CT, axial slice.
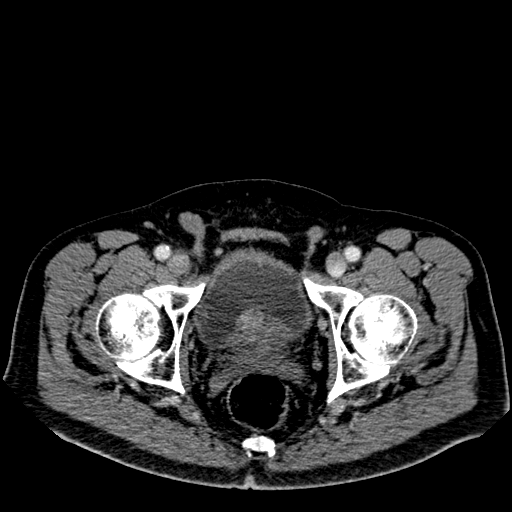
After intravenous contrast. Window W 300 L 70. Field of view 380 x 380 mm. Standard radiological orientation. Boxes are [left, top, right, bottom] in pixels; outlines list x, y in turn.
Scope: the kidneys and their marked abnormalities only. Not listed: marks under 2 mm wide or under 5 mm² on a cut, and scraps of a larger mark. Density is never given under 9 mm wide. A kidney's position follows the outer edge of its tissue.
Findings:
The slice lies below the level of the kidney, by roughly 15 cm; no kidney tissue is cut.